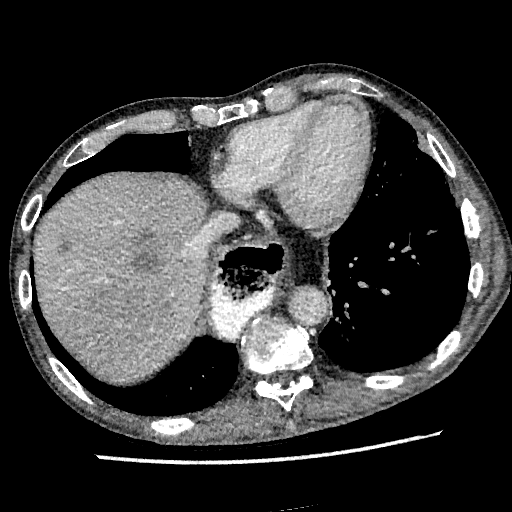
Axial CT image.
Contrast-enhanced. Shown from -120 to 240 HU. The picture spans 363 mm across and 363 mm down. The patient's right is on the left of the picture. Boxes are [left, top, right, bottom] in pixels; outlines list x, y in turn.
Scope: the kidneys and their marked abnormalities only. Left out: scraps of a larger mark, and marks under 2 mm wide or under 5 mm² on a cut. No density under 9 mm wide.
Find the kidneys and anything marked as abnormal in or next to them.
The slice lies above the level of the kidneys, by roughly 3 cm; no kidney tissue is cut.